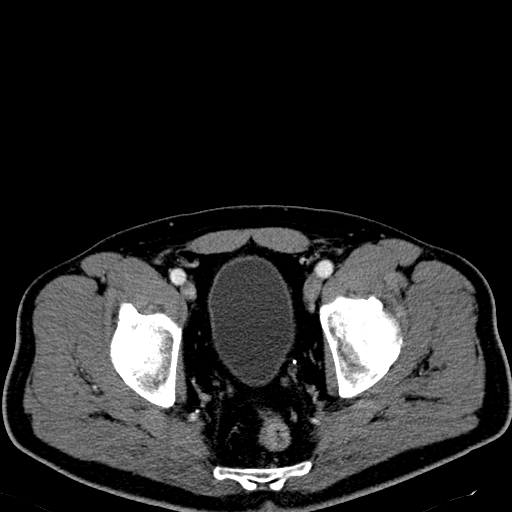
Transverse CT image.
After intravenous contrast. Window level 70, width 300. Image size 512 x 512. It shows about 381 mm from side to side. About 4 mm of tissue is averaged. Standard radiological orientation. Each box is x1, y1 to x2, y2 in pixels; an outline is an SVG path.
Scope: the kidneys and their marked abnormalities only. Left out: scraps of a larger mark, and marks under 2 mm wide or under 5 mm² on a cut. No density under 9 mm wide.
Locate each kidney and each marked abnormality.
This slice is about 17 cm below the level of the kidneys and shows no kidney.